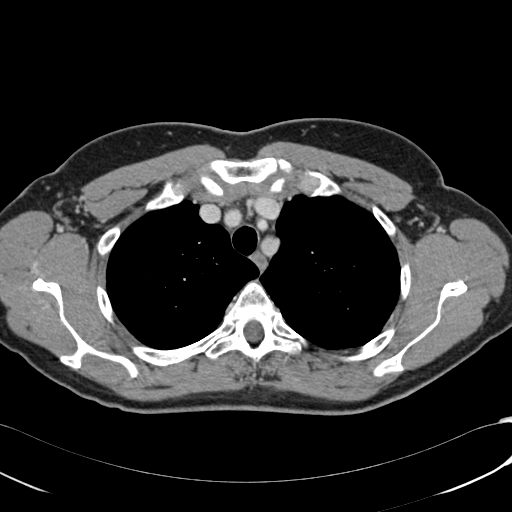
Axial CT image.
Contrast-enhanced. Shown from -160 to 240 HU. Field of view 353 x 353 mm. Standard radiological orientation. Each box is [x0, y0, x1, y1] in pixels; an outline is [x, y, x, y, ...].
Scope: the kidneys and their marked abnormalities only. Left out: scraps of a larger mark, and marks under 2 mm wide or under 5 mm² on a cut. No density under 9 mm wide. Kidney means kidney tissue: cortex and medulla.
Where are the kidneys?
No kidney is on this slice, which lies roughly 22 cm above the level of the kidneys.
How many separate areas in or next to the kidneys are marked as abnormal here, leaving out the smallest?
None.